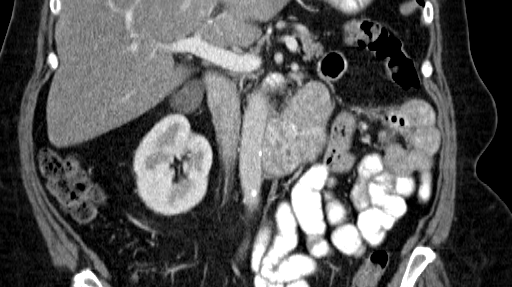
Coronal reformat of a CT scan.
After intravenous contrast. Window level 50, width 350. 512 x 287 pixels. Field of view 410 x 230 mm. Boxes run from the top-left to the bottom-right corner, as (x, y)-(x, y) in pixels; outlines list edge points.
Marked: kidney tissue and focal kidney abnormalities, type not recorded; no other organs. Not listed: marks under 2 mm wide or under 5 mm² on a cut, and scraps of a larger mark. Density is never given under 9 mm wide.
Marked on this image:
Right kidney tissue: (132, 113)-(213, 216). No left kidney on this image.
The right kidney shows no marked lesion here.